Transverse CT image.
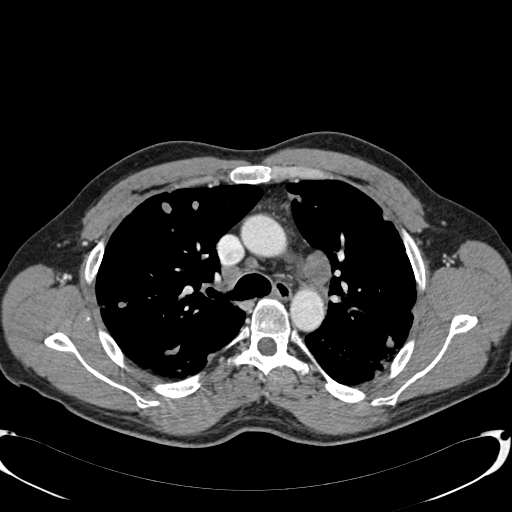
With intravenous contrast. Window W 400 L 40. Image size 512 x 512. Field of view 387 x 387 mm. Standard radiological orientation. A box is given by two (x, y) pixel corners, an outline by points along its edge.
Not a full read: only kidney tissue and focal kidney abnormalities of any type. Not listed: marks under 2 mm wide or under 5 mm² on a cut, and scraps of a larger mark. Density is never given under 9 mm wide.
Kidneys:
No kidney is on this slice, which lies roughly 16 cm above the level of the kidney.